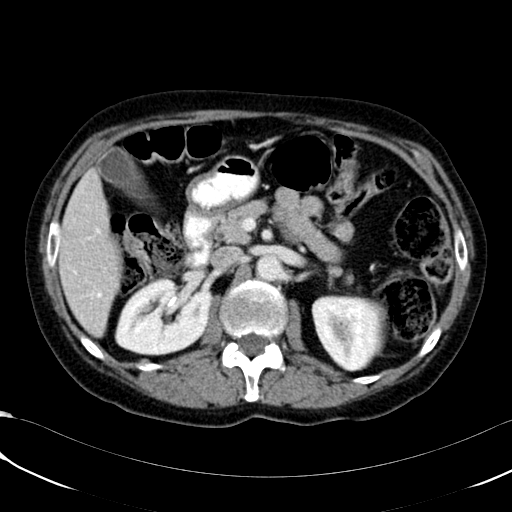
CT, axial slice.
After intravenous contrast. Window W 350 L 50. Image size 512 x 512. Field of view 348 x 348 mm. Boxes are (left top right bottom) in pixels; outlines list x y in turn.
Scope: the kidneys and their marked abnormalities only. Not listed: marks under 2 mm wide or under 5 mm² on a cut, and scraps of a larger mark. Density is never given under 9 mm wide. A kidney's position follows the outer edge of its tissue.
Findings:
Right kidney (113 278 212 357), cut through its middle third. Left kidney tissue: (310 295 385 373); the slice crosses its upper third.
No lesion is recorded in either kidney on this cut.